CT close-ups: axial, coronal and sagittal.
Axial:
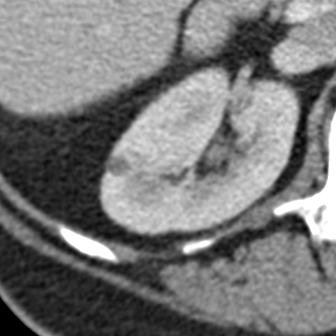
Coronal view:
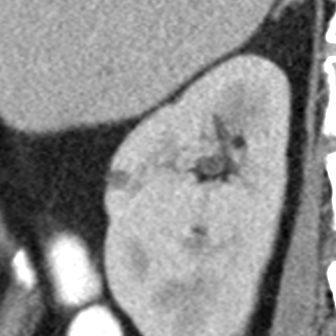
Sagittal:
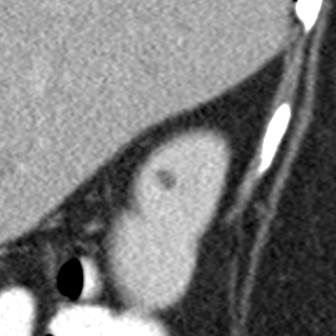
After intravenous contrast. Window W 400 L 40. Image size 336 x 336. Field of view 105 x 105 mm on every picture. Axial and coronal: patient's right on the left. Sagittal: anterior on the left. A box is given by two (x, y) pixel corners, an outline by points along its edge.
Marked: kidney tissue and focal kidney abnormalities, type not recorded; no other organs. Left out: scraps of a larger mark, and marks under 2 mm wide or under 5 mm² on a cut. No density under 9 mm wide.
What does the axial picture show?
The right renal parenchyma is at (96, 64)-(302, 240).
The right kidney has an abnormality of 7 x 6 mm, lateral part, outline (118, 155) (125, 156) (129, 158) (130, 160) (130, 168) (126, 173) (118, 174) (112, 172) (109, 169) (109, 163) (111, 159) (114, 156).
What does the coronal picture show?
The right renal parenchyma is at (100, 51)-(294, 335) (partly outside the picture).
The right kidney has an abnormality of 8 x 6 mm, lateral part, outline (115, 169) (126, 169) (130, 173) (132, 177) (132, 181) (128, 185) (121, 188) (110, 186) (106, 180).
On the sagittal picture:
Right kidney (106, 127)-(233, 313).
7 x 5 mm abnormality of the right kidney, at (153, 167)-(177, 189).
The abnormality at (107, 153)-(132, 176) (axial), (104, 167)-(134, 190) (coronal) and (153, 167)-(177, 189) (sagittal) is one and the same: right kidney, lateral part, at the junction of the middle third and upper third, 8 mm wide, 6 mm deep and 6 mm tall on these cuts.